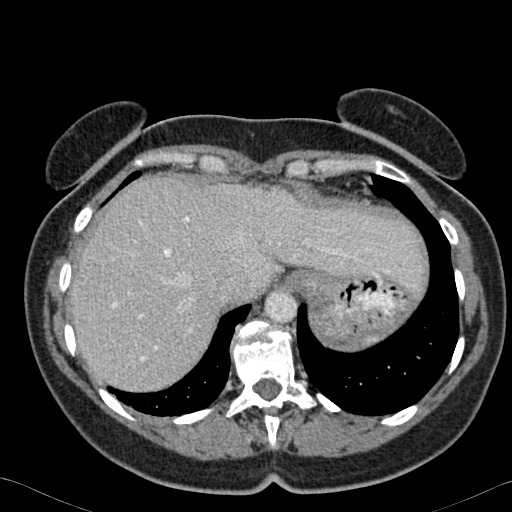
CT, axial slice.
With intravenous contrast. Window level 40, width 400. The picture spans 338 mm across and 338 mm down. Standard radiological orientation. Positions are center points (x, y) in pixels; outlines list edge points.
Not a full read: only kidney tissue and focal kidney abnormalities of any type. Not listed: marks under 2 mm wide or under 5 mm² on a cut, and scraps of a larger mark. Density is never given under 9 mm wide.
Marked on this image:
This slice is less than 3 cm above the level of the kidneys and shows no kidney.